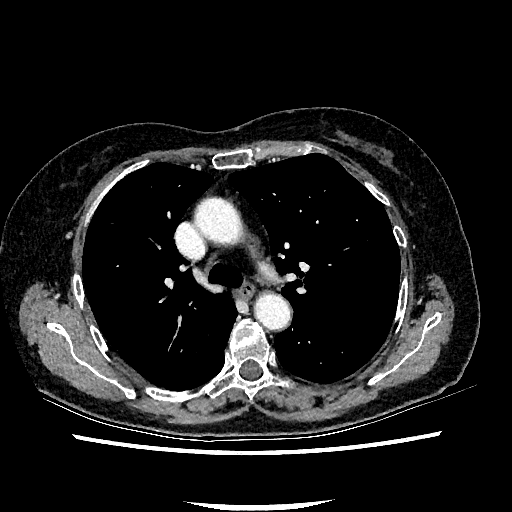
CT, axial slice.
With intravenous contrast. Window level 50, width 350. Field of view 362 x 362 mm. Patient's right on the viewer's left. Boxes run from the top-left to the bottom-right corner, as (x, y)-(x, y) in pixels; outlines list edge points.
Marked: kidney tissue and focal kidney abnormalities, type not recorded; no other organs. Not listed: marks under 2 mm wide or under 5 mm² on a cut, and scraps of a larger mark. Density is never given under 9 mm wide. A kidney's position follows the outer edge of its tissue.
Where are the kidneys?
This slice is roughly 18 cm above the level of the kidneys and shows no kidney.
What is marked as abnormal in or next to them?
None.